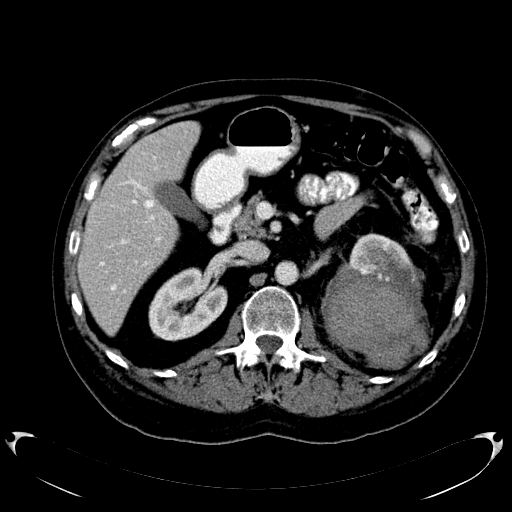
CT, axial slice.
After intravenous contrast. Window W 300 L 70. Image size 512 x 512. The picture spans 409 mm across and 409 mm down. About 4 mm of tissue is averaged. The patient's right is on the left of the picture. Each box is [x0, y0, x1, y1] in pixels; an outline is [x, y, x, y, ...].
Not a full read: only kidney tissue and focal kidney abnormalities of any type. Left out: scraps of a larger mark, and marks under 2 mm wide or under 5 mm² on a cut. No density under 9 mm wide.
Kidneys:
Right kidney [147, 267, 230, 342]; the slice crosses its mid portion. Left kidney tissue: outline [368, 234, 382, 235, 401, 245, 406, 250, 413, 266, 401, 266, 400, 263, 397, 261, 386, 260, 378, 271, 376, 270, 370, 274, 364, 274, 357, 269, 350, 268, 350, 258, 354, 246, 361, 237].
Focal abnormality of the left kidney, 95 x 87 mm, outline [385, 260, 398, 261, 402, 266, 415, 266, 419, 270, 421, 275, 421, 300, 424, 308, 423, 324, 426, 332, 427, 345, 425, 352, 420, 356, 413, 356, 410, 360, 411, 362, 407, 366, 400, 369, 373, 367, 373, 365, 369, 365, 370, 362, 362, 353, 353, 349, 342, 348, 344, 347, 337, 344, 333, 340, 330, 333, 328, 332, 324, 321, 322, 309, 322, 299, 324, 298, 327, 290, 331, 286, 333, 279, 338, 274, 337, 272, 340, 271, 338, 269, 342, 267, 350, 267, 358, 269, 362, 273, 369, 274, 375, 270, 377, 271]; about 55 HU inside, darker than the nearby kidney tissue (about 95 HU).
No focal abnormality is recorded in the right kidney on this cut.